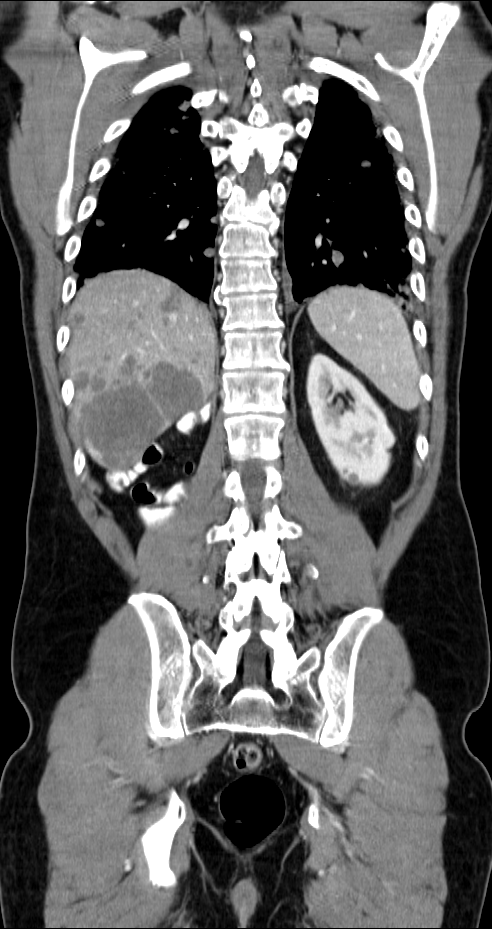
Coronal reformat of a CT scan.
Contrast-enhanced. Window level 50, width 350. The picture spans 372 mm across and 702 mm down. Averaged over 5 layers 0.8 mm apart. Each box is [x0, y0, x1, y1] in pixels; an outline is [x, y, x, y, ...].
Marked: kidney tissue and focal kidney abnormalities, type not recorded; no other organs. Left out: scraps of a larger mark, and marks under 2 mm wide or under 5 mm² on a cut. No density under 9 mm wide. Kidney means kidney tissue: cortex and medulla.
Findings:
The right kidney is absent. Left kidney tissue: outline [316, 353, 323, 353, 327, 355, 338, 365, 354, 375, 365, 387, 365, 389, 385, 415, 386, 420, 395, 437, 395, 442, 390, 450, 389, 468, 386, 474, 379, 482, 374, 484, 359, 483, 359, 477, 354, 473, 350, 475, 347, 479, 341, 476, 328, 457, 327, 452, 319, 438, 313, 422, 312, 412, 307, 396, 307, 381, 310, 364, 313, 355].
[{"finding": "lesion", "kidney": "left", "notes": "smaller than 5 mm in this plane", "location": "[343, 467, 348, 473]"},
{"finding": "lesion", "kidney": "left", "site": "lower third", "size": "8 by 8 mm", "location": "[347, 472, 360, 485]"}]